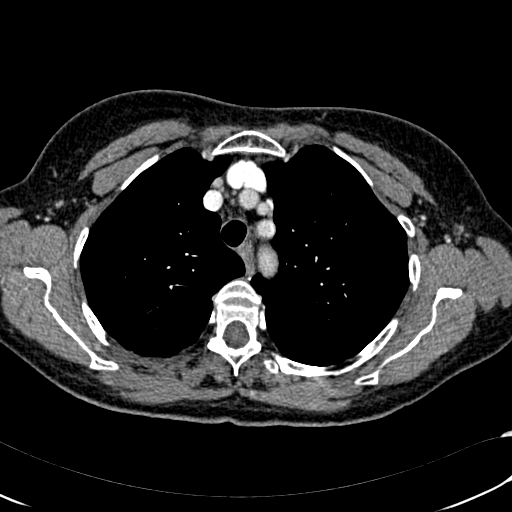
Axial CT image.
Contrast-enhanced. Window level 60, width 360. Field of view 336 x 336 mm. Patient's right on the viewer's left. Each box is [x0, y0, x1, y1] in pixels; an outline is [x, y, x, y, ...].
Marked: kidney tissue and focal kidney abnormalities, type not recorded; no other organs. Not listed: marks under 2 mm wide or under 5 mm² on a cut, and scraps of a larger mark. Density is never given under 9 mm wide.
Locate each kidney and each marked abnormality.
This slice is about 21 cm above the level of the kidneys and shows no kidney.